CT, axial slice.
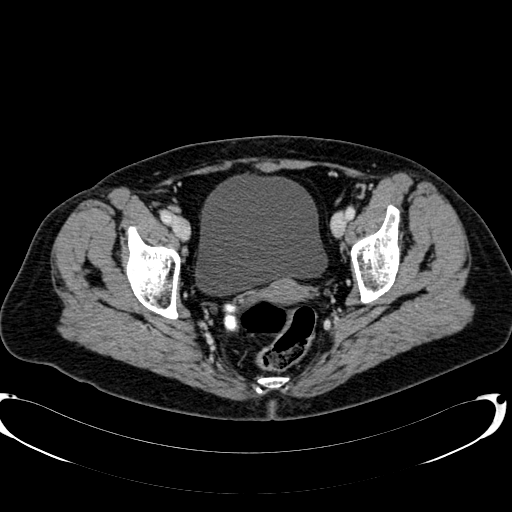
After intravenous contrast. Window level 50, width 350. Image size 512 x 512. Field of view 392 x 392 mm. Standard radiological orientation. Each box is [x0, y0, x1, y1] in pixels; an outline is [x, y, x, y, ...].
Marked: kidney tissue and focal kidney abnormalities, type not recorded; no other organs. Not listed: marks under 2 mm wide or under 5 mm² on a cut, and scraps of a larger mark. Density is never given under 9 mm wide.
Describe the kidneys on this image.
No kidney is on this slice, which lies roughly 14 cm below the level of the kidneys.